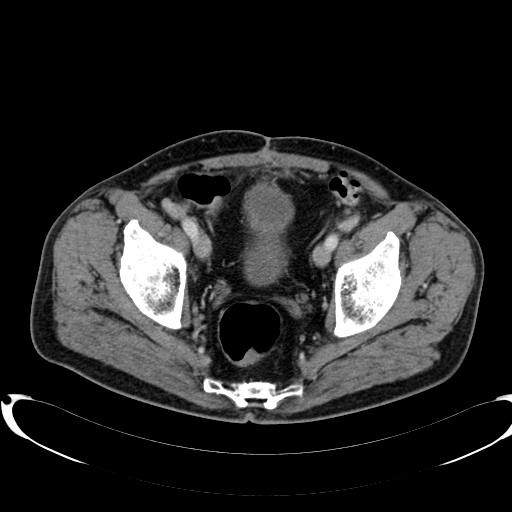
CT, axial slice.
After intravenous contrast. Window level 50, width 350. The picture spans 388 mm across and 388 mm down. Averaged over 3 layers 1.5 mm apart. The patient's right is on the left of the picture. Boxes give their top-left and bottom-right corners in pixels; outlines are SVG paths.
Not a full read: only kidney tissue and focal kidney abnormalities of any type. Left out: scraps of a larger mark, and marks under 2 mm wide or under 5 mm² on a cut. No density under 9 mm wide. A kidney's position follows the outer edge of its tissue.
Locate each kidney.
This slice is about 12 cm below the level of the kidneys and shows no kidney.
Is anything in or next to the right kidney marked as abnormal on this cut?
No.
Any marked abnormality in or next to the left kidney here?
No.